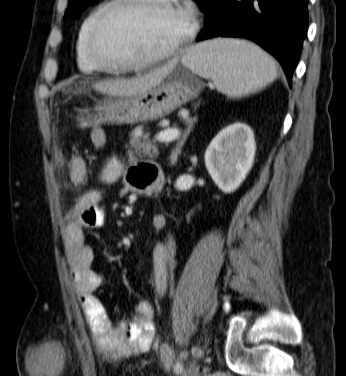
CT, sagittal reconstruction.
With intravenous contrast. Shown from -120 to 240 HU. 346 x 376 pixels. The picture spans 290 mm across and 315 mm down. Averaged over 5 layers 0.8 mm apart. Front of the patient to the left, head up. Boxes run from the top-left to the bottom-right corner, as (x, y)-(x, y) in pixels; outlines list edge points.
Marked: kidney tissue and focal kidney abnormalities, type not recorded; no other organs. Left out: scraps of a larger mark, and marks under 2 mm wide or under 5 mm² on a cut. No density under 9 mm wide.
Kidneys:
Left kidney tissue: outline (233, 122) (245, 122) (253, 129) (255, 139) (255, 156) (252, 168) (239, 188) (232, 193) (223, 193) (218, 189) (211, 179) (205, 166) (204, 154) (211, 140) (214, 138) (216, 134) (221, 129).